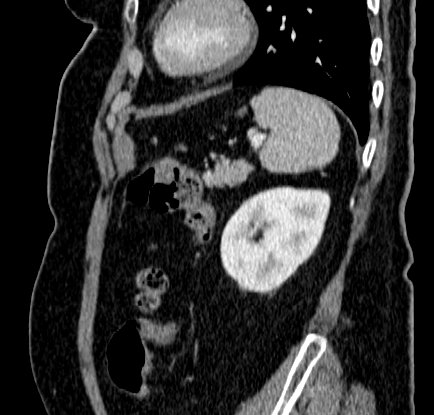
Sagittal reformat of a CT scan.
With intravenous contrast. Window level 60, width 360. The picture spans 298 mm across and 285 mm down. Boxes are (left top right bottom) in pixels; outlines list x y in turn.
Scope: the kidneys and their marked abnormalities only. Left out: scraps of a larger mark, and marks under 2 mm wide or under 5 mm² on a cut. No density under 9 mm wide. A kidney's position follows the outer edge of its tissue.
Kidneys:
The left renal parenchyma is at (218 183 333 294).
No focal abnormality is marked in the left kidney on this image.